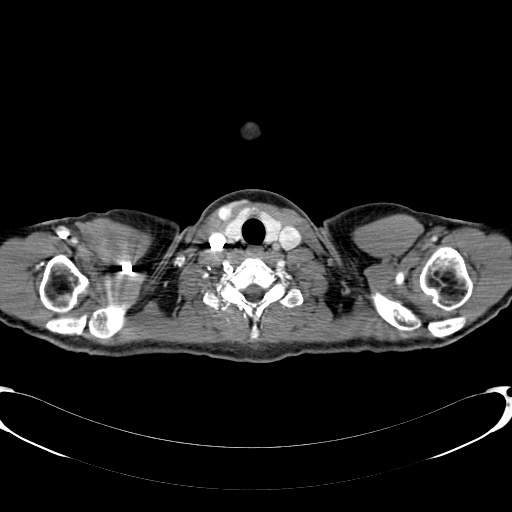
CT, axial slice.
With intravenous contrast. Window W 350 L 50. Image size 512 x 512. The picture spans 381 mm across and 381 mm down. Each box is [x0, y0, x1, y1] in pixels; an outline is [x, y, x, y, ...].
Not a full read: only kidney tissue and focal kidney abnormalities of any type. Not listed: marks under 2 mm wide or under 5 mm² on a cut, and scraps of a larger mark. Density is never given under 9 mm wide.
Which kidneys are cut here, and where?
This slice is about 27 cm above the level of the kidneys and shows no kidney.
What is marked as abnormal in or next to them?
None.